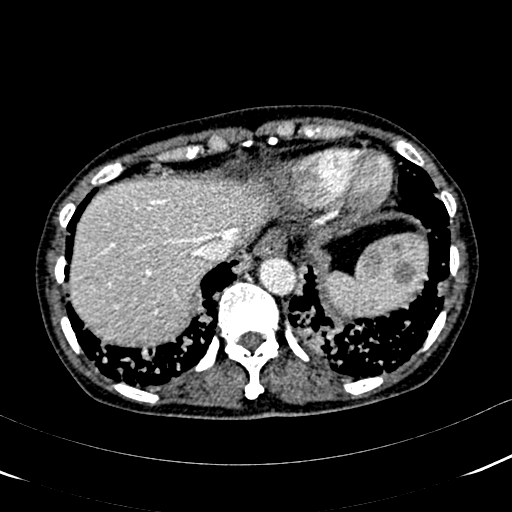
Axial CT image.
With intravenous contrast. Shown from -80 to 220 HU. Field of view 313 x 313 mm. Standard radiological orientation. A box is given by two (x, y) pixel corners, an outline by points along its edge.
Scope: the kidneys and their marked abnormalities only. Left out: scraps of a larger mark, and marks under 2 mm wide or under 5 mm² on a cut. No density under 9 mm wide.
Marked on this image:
The slice lies above the level of the kidneys, by about 3 cm; no kidney tissue is cut.